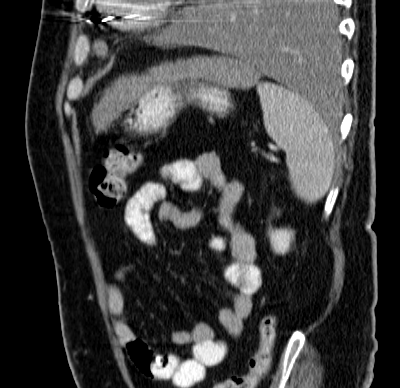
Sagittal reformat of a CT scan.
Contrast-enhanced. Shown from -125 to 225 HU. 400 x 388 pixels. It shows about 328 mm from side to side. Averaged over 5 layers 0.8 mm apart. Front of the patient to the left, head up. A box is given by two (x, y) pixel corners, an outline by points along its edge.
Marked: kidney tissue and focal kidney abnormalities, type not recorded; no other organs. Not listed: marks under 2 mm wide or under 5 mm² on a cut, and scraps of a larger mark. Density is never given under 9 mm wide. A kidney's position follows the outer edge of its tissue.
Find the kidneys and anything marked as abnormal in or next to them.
Left kidney tissue: outline (281, 229) (288, 230) (291, 232) (292, 233) (292, 240) (290, 243) (289, 250) (285, 254) (277, 254) (272, 247) (272, 243) (270, 241) (270, 233) (274, 230) (280, 230).